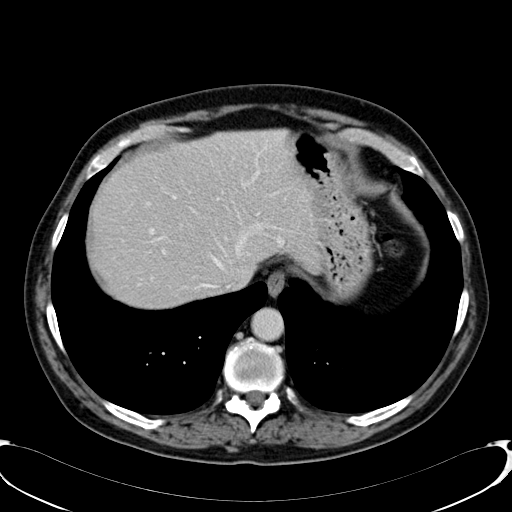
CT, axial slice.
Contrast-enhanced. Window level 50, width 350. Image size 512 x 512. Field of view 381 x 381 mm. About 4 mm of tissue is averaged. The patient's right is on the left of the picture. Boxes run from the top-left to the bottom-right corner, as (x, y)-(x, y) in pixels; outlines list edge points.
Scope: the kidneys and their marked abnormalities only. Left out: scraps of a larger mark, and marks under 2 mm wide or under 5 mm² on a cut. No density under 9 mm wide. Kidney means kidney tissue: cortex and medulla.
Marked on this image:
The slice lies above the level of the kidneys, by about 6 cm; no kidney tissue is cut.